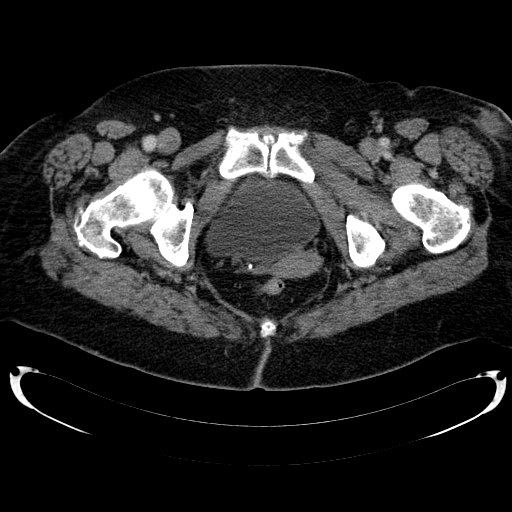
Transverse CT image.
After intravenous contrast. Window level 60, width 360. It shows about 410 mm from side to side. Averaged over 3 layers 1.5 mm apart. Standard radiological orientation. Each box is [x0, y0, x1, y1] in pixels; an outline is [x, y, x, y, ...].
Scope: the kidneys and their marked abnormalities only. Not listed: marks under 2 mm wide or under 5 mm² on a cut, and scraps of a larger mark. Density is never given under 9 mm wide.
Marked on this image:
This slice is about 18 cm below the level of the kidney and shows no kidney.